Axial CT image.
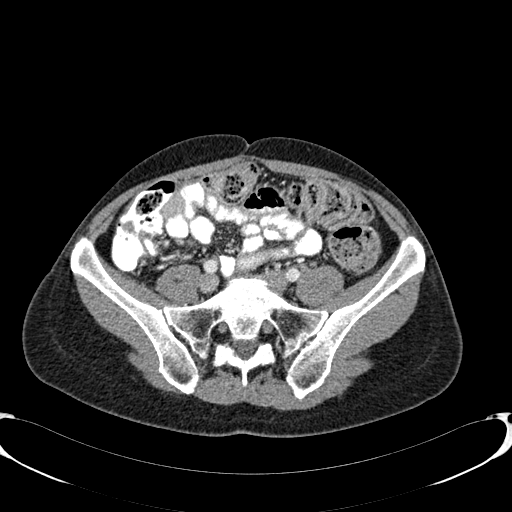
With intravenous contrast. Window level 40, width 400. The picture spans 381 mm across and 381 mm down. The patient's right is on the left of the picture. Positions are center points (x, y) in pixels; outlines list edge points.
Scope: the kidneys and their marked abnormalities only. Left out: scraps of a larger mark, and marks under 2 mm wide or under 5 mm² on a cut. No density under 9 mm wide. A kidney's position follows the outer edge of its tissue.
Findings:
The slice lies below the level of the kidneys, by about 7 cm; no kidney tissue is cut.